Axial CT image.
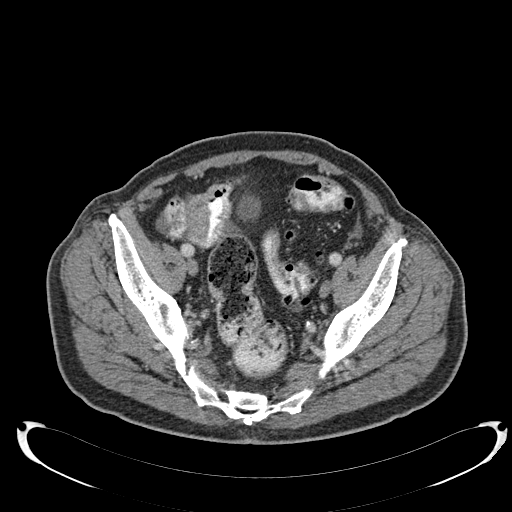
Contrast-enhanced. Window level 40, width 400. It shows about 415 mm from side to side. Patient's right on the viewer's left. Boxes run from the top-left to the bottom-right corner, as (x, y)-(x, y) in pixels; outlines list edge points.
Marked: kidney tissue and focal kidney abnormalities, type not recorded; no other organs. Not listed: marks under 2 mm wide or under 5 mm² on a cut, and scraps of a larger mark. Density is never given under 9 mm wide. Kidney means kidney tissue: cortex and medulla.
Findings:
This slice is about 10 cm below the level of the kidneys and shows no kidney.